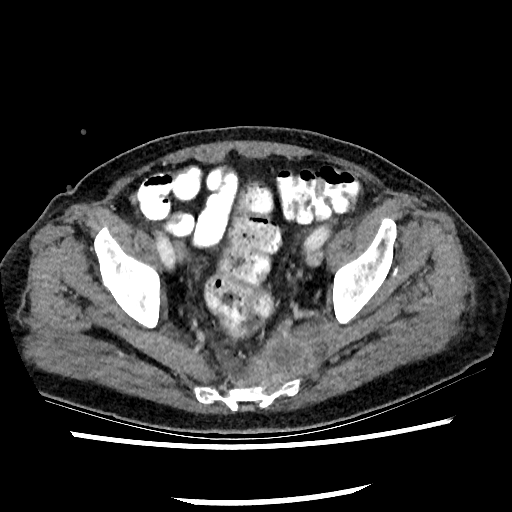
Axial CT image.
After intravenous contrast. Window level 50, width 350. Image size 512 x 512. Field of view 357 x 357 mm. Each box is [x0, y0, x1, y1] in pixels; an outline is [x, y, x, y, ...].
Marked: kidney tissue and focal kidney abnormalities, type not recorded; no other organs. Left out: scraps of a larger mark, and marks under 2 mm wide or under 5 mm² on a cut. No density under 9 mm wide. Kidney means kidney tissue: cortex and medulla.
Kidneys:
This slice is roughly 7 cm below the level of the kidneys and shows no kidney.